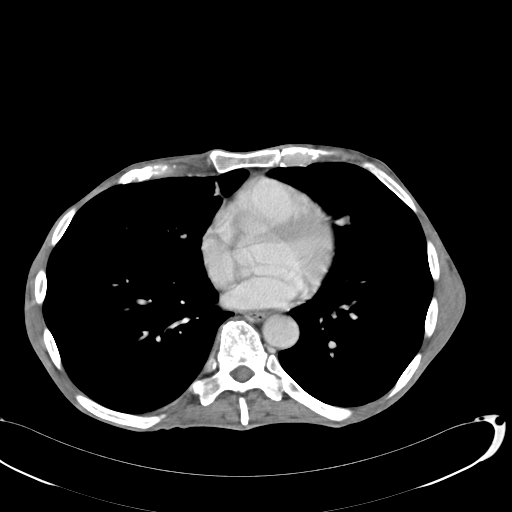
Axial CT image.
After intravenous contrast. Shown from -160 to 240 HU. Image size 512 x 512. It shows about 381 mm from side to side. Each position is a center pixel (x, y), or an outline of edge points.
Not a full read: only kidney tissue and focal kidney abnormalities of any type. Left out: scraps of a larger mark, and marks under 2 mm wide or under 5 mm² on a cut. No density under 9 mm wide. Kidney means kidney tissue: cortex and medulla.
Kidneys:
The slice lies above the level of the kidney, by roughly 15 cm; no kidney tissue is cut.